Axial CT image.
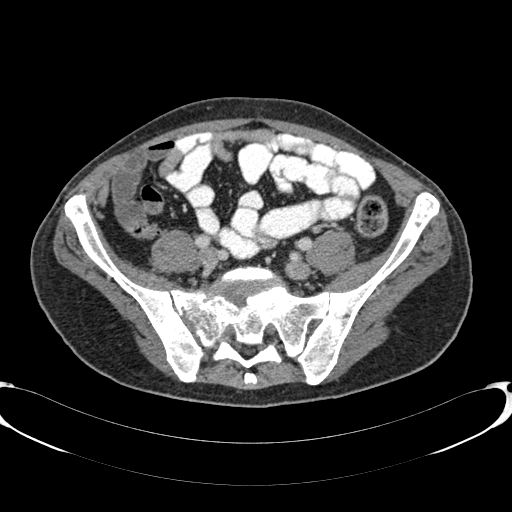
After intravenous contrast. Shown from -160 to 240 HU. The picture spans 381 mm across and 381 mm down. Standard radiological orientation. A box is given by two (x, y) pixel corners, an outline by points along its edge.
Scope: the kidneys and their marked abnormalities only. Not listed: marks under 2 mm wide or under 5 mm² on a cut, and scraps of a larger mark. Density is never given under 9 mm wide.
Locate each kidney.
No kidney is on this slice, which lies roughly 9 cm below the level of the kidneys.
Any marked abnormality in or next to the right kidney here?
No.
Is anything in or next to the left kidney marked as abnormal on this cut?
No.